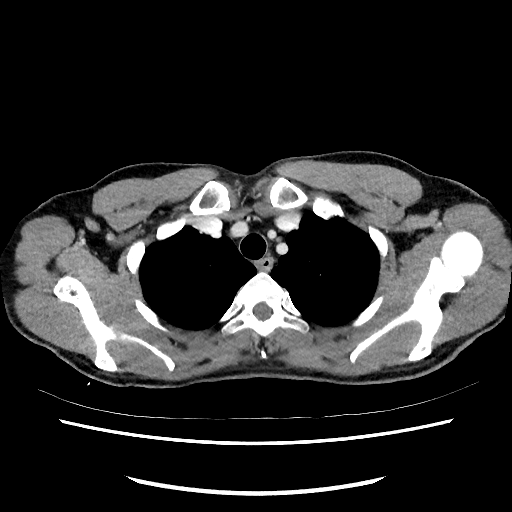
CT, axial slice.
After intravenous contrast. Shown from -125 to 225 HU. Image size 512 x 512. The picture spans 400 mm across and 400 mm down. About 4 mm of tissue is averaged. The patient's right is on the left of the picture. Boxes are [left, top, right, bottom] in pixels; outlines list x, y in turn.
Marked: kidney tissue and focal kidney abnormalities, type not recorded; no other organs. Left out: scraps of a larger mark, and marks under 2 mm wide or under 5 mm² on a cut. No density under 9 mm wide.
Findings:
The slice lies above the level of the kidneys, by roughly 25 cm; no kidney tissue is cut.